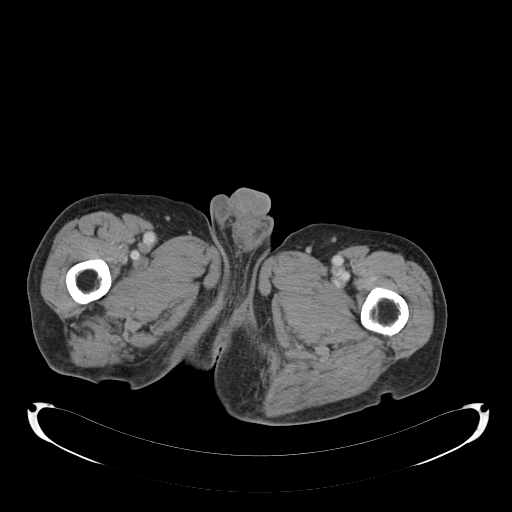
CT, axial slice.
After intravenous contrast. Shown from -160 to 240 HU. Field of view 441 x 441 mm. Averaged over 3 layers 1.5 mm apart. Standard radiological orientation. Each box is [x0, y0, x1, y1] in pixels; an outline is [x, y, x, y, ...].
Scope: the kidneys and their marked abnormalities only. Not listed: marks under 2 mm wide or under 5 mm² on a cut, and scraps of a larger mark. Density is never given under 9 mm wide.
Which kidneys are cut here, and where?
No kidney is on this slice, which lies roughly 22 cm below the level of the kidneys.
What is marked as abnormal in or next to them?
None.